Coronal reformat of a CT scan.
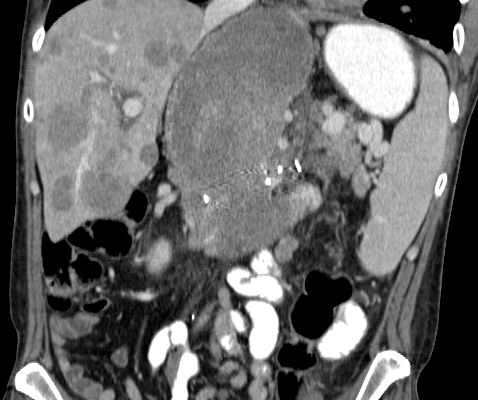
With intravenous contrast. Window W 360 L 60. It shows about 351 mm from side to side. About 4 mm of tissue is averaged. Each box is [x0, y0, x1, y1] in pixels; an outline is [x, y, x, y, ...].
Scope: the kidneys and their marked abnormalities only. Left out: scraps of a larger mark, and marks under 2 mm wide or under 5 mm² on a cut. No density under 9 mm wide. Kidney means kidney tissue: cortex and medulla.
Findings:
The right renal parenchyma is at [147, 239, 173, 274]. The left kidney is not seen on this cut.
The right kidney shows no marked focal abnormality here.